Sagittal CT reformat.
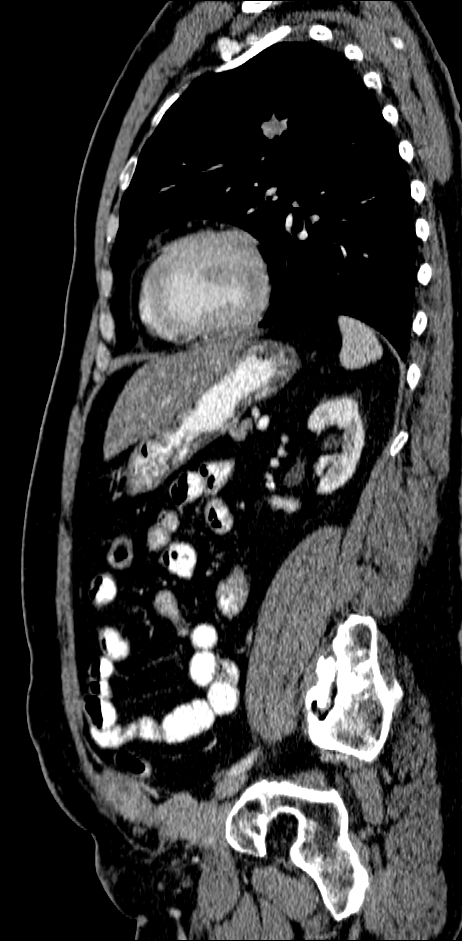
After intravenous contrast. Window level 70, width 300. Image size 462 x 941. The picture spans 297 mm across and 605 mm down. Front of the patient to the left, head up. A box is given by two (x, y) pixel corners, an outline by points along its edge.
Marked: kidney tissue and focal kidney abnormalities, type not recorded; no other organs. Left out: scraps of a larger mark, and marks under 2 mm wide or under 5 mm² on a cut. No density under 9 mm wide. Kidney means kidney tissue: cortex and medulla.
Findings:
Left kidney tissue: in two parts, outline (270, 495) (284, 495) (290, 499) (293, 499) (296, 508) (295, 509) (282, 509) (280, 507) (273, 507) (271, 504) and outline (331, 397) (355, 397) (357, 399) (363, 429) (363, 444) (359, 464) (352, 476) (341, 486) (338, 486) (331, 493) (321, 493) (317, 486) (326, 477) (331, 465) (342, 449) (342, 430) (341, 428) (339, 429) (337, 425) (328, 425) (323, 430) (311, 430) (308, 427) (308, 419) (314, 413) (314, 411) (318, 409) (321, 404).
No focal abnormality is marked in the left kidney on this image.